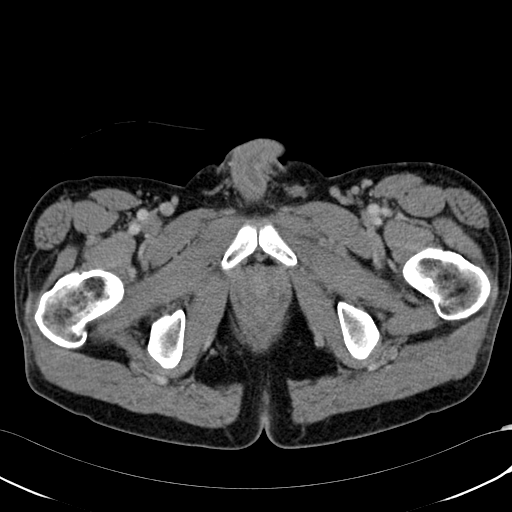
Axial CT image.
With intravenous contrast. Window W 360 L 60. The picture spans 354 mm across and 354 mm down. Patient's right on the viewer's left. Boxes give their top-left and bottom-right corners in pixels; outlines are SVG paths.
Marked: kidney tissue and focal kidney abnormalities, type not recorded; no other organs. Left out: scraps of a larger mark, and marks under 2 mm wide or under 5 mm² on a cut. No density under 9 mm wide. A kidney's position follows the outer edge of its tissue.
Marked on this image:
The slice lies below the level of the kidneys, by about 20 cm; no kidney tissue is cut.